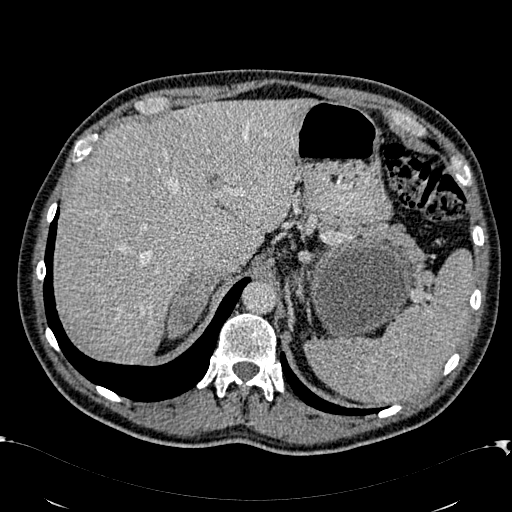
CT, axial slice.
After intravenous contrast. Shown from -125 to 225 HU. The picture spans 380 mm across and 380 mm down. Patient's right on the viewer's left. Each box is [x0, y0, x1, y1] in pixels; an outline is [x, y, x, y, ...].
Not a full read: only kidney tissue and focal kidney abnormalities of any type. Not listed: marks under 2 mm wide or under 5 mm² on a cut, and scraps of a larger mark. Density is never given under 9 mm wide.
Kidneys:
The right kidney is not seen on this cut. No left kidney tissue is outlined on this cut, only the focal abnormality.
The left kidney has a focal abnormality of 79 x 68 mm, outline [364, 239, 376, 240, 389, 245, 404, 259, 410, 274, 410, 281, 406, 295, 399, 306, 397, 313, 391, 317, 387, 322, 373, 331, 358, 335, 329, 334, 324, 329, 322, 322, 315, 310, 315, 303, 311, 291, 312, 281, 316, 268, 322, 259, 335, 247, 344, 243]; about 20 HU inside.